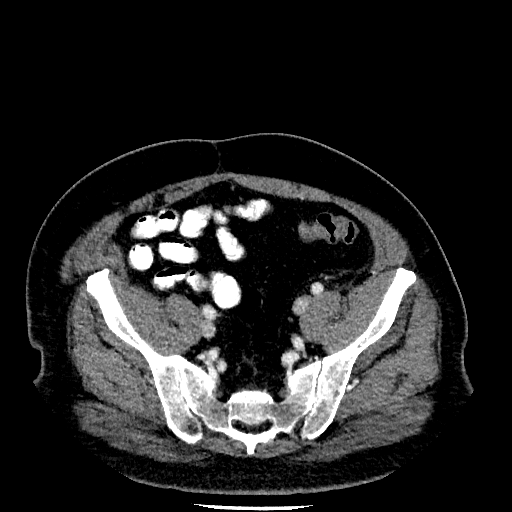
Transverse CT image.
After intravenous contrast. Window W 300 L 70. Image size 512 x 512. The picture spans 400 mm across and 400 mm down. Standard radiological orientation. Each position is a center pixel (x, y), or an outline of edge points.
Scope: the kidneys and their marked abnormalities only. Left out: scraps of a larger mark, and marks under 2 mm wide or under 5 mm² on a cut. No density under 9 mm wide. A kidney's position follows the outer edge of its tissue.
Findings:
This slice is about 8 cm below the level of the kidney and shows no kidney.